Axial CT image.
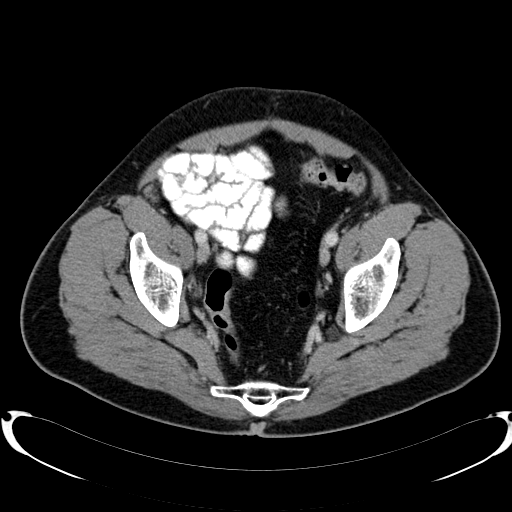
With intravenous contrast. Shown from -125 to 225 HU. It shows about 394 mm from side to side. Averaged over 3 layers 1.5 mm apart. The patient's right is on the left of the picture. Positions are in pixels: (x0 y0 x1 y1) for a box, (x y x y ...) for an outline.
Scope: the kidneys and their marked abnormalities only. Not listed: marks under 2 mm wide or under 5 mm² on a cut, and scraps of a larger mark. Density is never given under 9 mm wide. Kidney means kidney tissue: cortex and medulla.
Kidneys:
No kidney is on this slice, which lies roughly 13 cm below the level of the kidneys.